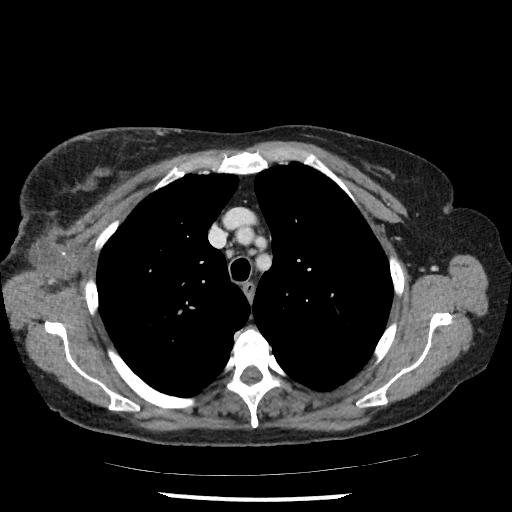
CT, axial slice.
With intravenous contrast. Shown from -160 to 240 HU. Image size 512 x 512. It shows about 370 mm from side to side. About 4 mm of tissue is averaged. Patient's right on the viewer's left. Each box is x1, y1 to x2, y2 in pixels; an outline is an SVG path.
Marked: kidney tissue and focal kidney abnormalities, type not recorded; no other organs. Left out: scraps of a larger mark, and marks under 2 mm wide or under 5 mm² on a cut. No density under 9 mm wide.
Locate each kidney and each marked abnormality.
The slice lies above the level of the kidneys, by about 21 cm; no kidney tissue is cut.